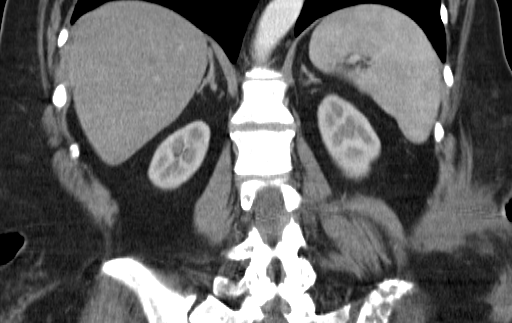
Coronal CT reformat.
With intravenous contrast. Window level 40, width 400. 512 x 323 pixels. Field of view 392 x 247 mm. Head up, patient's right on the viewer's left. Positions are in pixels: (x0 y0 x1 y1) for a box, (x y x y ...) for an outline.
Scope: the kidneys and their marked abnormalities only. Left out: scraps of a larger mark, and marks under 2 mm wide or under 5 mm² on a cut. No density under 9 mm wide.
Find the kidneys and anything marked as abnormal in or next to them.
Right kidney tissue: outline (197 120 206 122 210 130 209 145 206 156 192 176 180 187 169 190 156 186 149 179 149 173 151 162 157 149 165 139 176 130). Left kidney tissue: outline (328 94 338 94 343 99 352 103 370 122 380 142 379 152 376 158 370 164 369 170 361 178 350 178 347 176 332 157 324 144 323 136 318 125 319 105).
No lesion is recorded in either kidney on this cut.